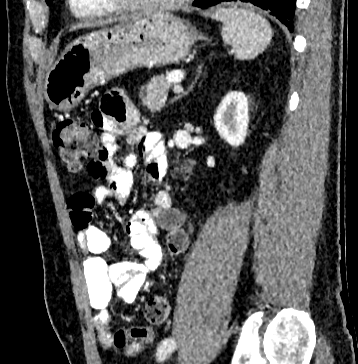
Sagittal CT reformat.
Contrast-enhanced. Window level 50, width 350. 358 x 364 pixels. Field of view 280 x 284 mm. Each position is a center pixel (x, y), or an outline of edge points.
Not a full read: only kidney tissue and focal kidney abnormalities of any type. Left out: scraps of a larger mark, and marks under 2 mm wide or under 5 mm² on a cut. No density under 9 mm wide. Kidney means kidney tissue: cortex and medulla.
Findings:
Left kidney tissue: outline (231, 91) (242, 92) (248, 99) (249, 107) (248, 132) (246, 134) (244, 141) (237, 146) (233, 146) (225, 142) (219, 136) (216, 127) (214, 126) (214, 116) (216, 114) (218, 106) (223, 97).
The left kidney shows no marked lesion here.